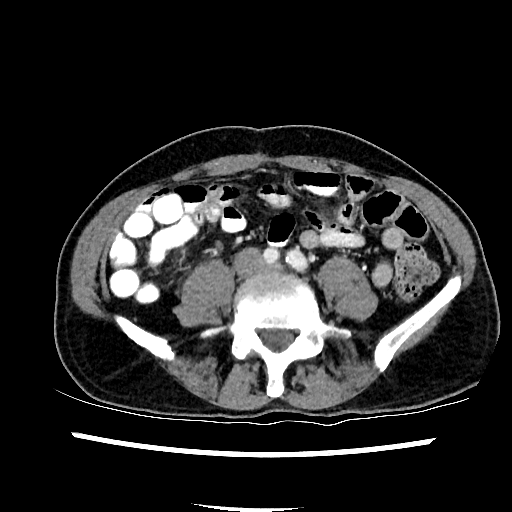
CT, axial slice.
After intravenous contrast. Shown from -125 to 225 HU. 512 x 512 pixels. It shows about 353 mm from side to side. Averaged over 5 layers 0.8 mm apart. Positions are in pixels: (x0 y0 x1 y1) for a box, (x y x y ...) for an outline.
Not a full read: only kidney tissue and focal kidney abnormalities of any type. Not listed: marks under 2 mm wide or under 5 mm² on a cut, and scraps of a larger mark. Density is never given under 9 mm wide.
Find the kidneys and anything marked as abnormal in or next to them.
This slice is roughly 5 cm below the level of the kidneys and shows no kidney.